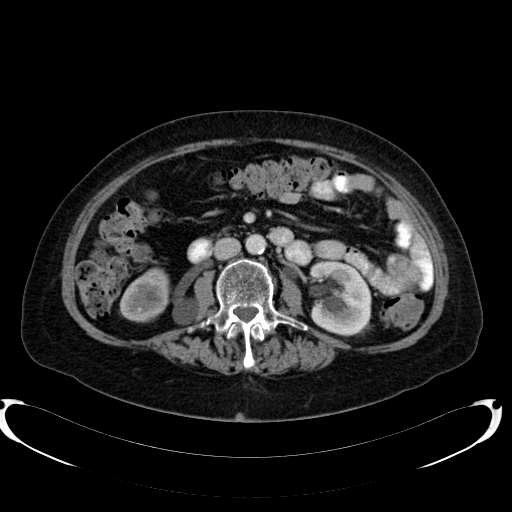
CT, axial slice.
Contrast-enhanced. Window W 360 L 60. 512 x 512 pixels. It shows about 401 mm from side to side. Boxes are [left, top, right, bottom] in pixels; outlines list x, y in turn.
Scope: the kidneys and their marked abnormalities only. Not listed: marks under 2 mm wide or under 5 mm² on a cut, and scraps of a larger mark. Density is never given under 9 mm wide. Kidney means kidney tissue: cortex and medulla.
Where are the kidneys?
The right renal parenchyma is at [118, 266, 171, 324], at the level of its lower pole. The left renal parenchyma is at [308, 260, 374, 338].
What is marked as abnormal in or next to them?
No focal lesion is recorded in either kidney on this cut.